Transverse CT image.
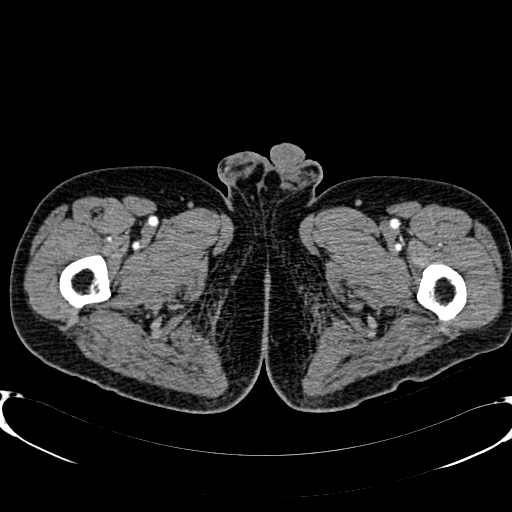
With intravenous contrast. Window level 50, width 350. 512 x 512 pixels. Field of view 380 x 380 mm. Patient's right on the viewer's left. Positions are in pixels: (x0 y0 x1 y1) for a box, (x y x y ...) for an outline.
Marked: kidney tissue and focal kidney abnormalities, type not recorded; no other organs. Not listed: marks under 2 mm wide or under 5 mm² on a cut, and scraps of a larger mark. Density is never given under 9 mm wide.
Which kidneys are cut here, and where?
This slice is about 28 cm below the level of the kidneys and shows no kidney.
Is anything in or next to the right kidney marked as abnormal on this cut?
No.
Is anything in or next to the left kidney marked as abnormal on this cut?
No.